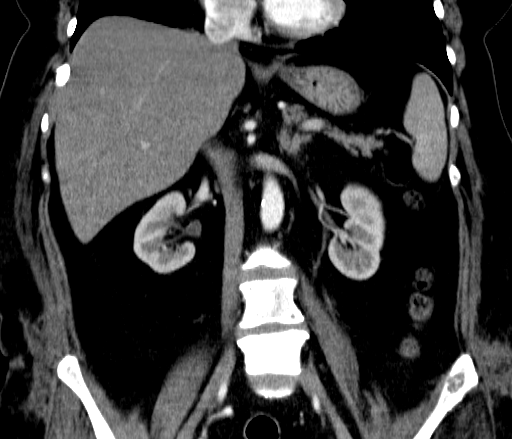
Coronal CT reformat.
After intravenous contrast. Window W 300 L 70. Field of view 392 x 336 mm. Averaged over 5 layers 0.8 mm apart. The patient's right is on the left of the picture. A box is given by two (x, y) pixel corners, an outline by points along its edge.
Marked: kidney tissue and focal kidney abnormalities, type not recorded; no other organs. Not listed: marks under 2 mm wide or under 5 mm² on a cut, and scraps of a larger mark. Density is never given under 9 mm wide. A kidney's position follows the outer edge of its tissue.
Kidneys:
The right renal parenchyma is at (132, 189)-(197, 276). Left kidney tissue: (327, 184)-(388, 282).
No focal abnormality is recorded in either kidney on this cut.